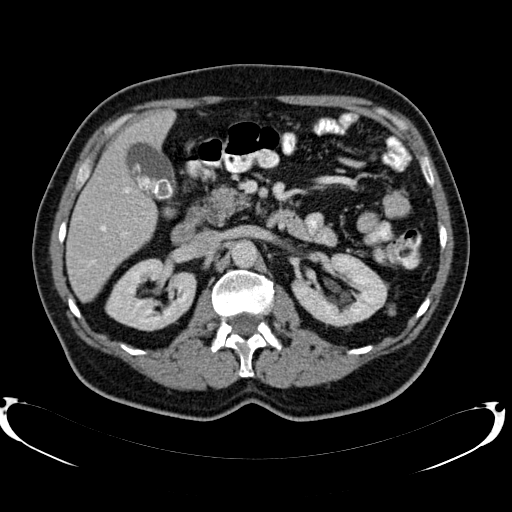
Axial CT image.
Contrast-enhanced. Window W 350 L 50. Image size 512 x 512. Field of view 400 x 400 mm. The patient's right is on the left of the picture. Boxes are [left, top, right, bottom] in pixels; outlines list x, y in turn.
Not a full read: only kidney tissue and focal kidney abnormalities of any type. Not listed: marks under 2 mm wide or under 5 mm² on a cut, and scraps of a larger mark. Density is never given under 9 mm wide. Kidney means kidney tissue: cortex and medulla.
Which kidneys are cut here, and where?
Right kidney [105, 257, 198, 332], at the level of its mid portion. The left renal parenchyma is at [291, 252, 389, 328], cut through its mid portion.
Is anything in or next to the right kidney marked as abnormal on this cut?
No. The right kidney shows no marked lesion here.
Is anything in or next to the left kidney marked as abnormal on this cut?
Yes. Left renal lesion, at [388, 304, 399, 315]; seen only at its margin on this cut.